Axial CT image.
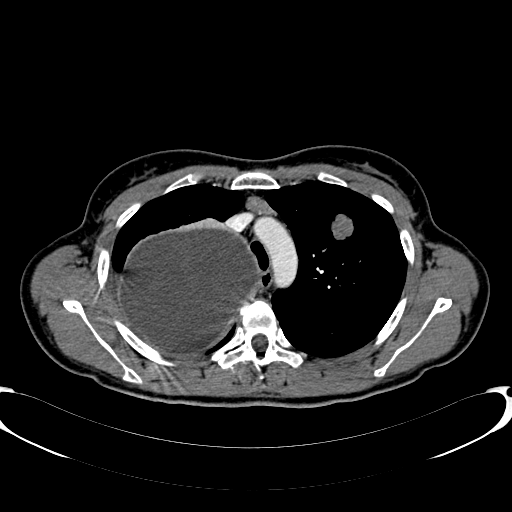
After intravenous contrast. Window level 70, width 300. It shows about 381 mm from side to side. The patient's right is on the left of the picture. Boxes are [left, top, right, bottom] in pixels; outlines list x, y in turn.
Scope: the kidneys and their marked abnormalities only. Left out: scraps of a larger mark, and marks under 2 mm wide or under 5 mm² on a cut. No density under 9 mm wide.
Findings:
The slice lies above the level of the kidneys, by roughly 18 cm; no kidney tissue is cut.